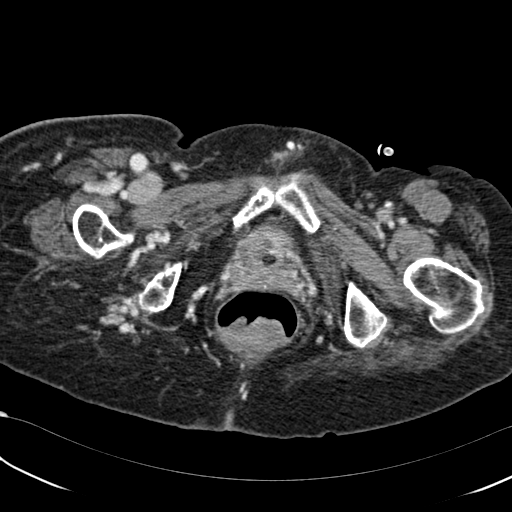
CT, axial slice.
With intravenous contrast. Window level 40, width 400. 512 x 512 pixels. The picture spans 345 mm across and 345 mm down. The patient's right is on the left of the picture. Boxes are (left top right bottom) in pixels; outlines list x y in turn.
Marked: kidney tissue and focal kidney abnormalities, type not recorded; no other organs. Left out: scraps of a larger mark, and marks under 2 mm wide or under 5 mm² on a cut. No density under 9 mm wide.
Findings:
The slice lies below the level of the kidney, by roughly 21 cm; no kidney tissue is cut.